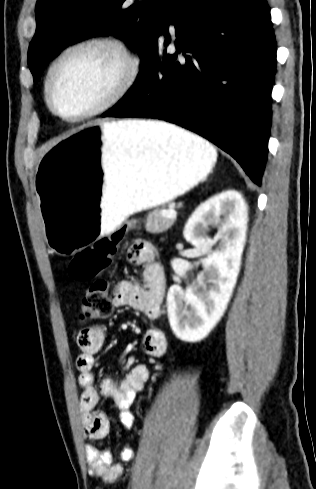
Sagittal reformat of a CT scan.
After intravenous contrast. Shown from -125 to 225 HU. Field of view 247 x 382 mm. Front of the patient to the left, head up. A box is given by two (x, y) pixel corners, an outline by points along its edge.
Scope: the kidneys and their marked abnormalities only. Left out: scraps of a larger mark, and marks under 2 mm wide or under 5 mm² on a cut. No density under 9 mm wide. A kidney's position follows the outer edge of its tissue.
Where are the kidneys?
Left kidney tissue: (164, 188)-(250, 344).
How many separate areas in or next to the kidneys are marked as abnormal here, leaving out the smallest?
None.
The left kidney shows no marked lesion here.